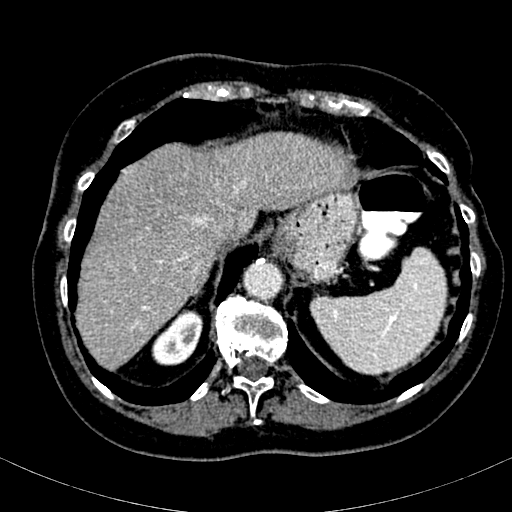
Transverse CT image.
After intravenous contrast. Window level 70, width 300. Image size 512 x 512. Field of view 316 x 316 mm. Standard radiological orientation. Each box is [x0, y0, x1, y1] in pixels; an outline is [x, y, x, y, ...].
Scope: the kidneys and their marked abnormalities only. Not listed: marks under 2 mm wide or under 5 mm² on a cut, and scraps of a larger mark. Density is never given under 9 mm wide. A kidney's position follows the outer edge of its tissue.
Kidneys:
Right kidney tissue: [152, 311, 203, 367], at the level of its upper pole. No left kidney on this image.
No focal abnormality is marked in the right kidney on this image.